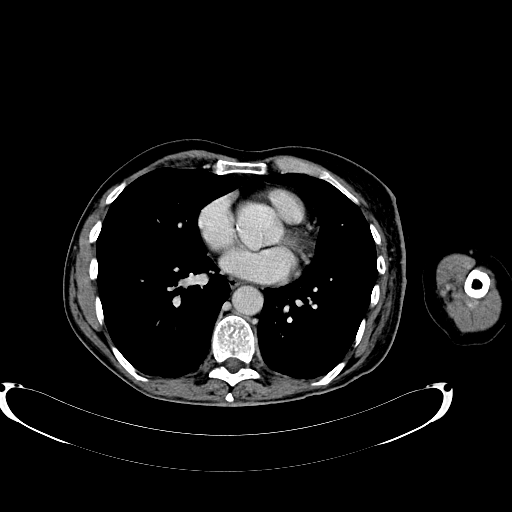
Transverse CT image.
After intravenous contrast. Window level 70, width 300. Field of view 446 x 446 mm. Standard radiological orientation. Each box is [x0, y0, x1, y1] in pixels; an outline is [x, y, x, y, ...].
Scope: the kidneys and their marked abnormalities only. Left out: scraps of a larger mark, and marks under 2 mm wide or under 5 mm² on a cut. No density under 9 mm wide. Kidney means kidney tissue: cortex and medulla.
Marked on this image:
This slice is roughly 11 cm above the level of the kidneys and shows no kidney.